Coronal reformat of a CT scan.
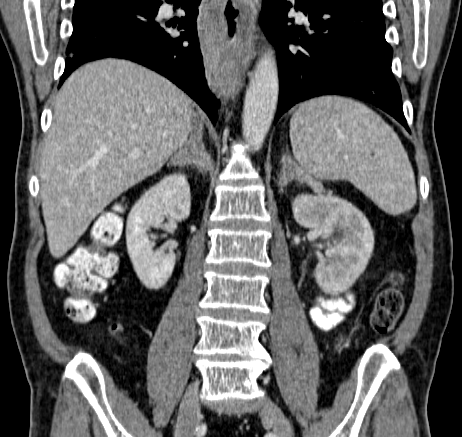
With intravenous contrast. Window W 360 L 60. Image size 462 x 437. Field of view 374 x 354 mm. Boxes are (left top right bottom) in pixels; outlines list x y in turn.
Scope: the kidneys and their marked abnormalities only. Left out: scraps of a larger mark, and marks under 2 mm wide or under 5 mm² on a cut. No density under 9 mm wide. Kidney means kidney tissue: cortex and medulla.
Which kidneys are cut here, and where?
Right kidney (125 174 193 291). Left kidney (290 192 377 296).
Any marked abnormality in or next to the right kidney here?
No. No lesion is recorded in the right kidney on this cut.
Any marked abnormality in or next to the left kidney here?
Yes. Lesion in the left renal pelvis, at (304 255 314 264); only its edge is cut here.